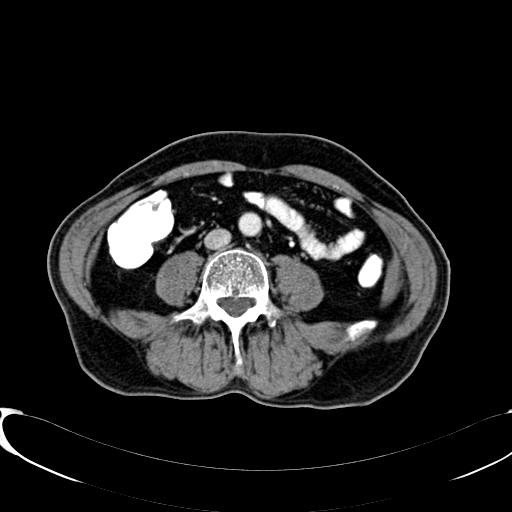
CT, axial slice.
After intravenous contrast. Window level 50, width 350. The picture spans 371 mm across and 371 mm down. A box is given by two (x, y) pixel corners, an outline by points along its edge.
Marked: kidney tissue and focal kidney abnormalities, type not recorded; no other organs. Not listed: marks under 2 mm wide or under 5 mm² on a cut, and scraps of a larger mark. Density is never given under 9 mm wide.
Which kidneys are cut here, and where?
This slice is about 3 cm below the level of the kidneys and shows no kidney.
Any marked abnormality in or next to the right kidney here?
No.
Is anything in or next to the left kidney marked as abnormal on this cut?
No.